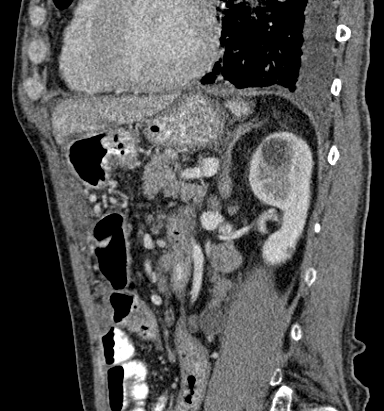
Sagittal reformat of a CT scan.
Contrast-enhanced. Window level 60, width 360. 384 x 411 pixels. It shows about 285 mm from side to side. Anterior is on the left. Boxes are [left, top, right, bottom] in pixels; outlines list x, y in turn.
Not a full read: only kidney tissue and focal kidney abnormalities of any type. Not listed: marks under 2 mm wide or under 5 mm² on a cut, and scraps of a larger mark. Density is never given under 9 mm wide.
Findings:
Left kidney tissue: outline [277, 132, 287, 132, 301, 136, 307, 142, 314, 158, 314, 170, 311, 184, 311, 197, 309, 199, 309, 207, 307, 211, 307, 218, 305, 220, 303, 232, 297, 240, 295, 247, 290, 247, 287, 250, 289, 255, 287, 259, 282, 263, 270, 263, 265, 258, 264, 245, 269, 236, 281, 227, 282, 212, 275, 207, 266, 206, 261, 203, 256, 197, 255, 193, 251, 188, 251, 182, 248, 180, 248, 166, 250, 156, 253, 150, 259, 145, 260, 158, 270, 167, 278, 169, 288, 164, 291, 160, 291, 158, 288, 155, 288, 146, 279, 138, 266, 139, 267, 136].
Abnormality of the left kidney, upper pole, 26 x 22 mm, at [259, 137, 293, 170]; mean about 5 HU, lower than the kidney tissue beside it (about 95 HU). The left kidney has an abnormality of 6 x 5 mm, posterior part, at [286, 246, 294, 256].
Summary: two marked abnormalities, the largest 26 x 22 mm on the left.